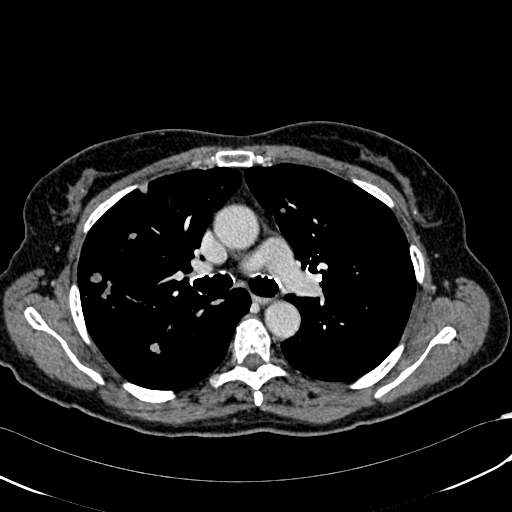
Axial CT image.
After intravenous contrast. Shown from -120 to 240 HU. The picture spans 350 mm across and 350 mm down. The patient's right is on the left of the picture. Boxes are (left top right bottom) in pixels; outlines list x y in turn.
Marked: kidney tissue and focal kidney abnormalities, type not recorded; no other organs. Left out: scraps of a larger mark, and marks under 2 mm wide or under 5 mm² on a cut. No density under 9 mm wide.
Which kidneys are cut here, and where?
This slice is about 17 cm above the level of the kidneys and shows no kidney.
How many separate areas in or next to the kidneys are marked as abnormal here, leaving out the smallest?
None.